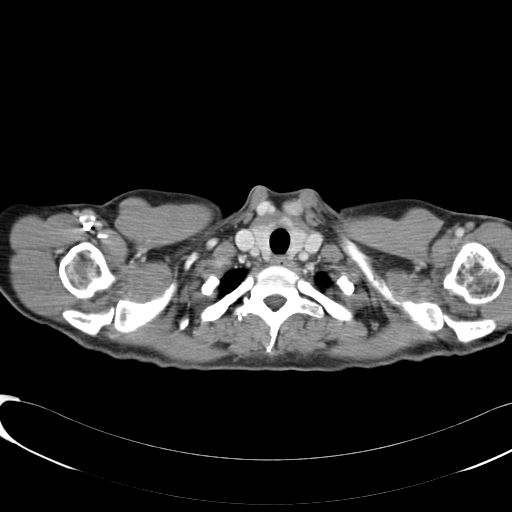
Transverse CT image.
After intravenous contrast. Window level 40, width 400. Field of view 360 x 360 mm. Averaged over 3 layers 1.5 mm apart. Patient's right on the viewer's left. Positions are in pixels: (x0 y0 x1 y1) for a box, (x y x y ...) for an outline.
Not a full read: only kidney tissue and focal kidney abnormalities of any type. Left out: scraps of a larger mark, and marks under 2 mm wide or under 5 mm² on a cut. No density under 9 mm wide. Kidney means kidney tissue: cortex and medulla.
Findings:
This slice is roughly 25 cm above the level of the kidneys and shows no kidney.